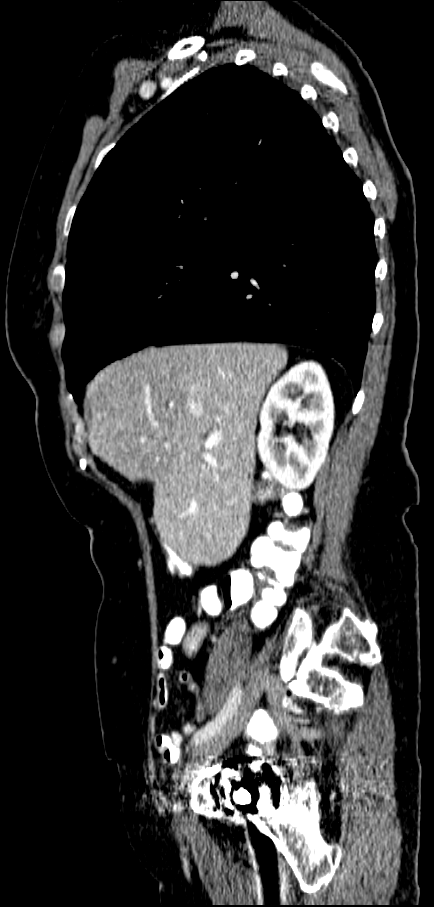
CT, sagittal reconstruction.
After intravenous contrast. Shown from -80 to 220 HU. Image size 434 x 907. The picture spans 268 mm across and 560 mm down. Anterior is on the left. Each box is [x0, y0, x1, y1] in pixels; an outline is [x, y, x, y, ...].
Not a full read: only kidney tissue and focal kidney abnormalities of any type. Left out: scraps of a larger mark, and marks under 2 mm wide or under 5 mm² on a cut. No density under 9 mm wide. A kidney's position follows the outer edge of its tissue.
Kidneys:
Right kidney tissue: outline [299, 362, 317, 362, 323, 368, 323, 371, 326, 375, 326, 378, 329, 382, 332, 391, 335, 420, 333, 432, 329, 442, 329, 449, 324, 459, 323, 466, 319, 468, 316, 473, 316, 476, 309, 486, 299, 491, 290, 491, 288, 489, 280, 488, 276, 476, 267, 468, 259, 454, 259, 436, 261, 433, 260, 413, 263, 409, 264, 402, 275, 383, 279, 380, 280, 377, 283, 377].
No focal lesion is recorded in the right kidney on this cut.